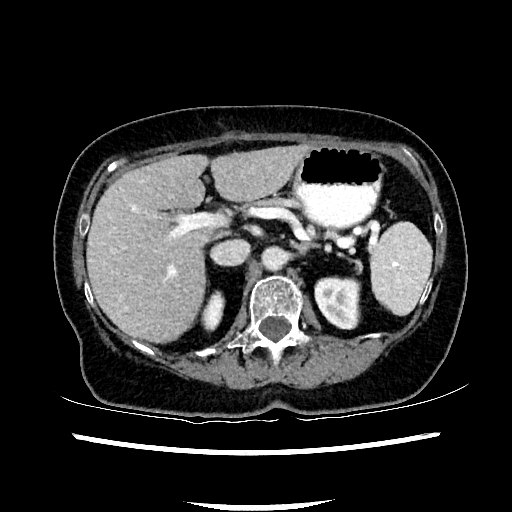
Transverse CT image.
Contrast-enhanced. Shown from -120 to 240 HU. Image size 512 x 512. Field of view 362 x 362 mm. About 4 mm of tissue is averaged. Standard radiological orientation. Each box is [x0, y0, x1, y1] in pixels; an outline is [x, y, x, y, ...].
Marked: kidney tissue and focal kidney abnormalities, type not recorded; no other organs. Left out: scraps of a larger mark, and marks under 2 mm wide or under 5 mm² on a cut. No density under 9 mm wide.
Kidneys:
Right kidney tissue: [202, 290, 226, 332]; the slice crosses its upper pole. Left kidney [313, 277, 361, 332]; the slice crosses its upper pole.
No focal lesion is recorded in either kidney on this cut.